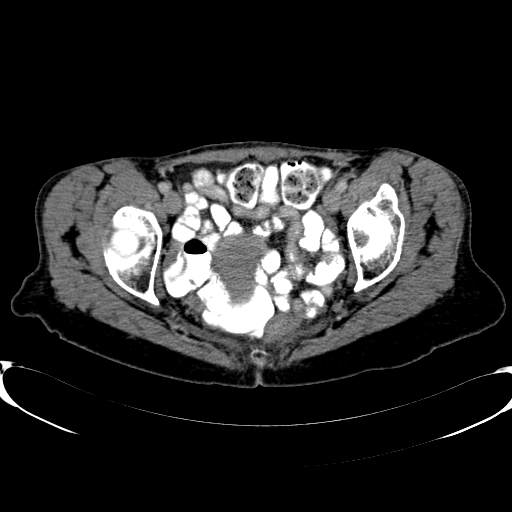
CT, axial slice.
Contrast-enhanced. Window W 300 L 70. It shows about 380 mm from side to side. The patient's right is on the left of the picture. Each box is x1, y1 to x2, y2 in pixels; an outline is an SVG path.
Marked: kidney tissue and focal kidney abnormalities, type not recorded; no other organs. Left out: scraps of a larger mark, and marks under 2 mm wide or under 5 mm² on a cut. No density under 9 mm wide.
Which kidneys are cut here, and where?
This slice is about 12 cm below the level of the kidneys and shows no kidney.
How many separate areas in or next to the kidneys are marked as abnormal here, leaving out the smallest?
None.